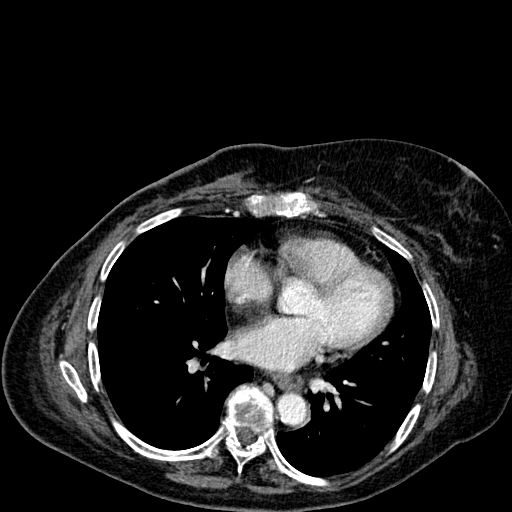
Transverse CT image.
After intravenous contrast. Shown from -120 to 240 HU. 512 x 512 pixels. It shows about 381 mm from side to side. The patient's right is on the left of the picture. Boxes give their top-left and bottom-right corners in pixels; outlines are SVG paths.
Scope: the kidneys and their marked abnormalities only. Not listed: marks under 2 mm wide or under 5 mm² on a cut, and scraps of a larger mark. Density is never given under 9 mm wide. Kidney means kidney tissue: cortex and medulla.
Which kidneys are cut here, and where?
No kidney is on this slice, which lies roughly 8 cm above the level of the kidneys.
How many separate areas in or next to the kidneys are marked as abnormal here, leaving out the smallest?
None.